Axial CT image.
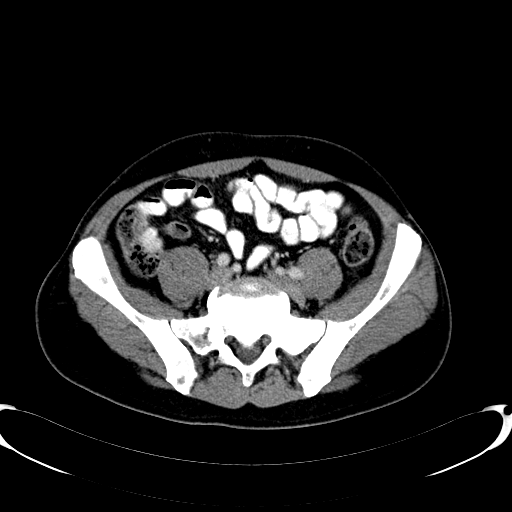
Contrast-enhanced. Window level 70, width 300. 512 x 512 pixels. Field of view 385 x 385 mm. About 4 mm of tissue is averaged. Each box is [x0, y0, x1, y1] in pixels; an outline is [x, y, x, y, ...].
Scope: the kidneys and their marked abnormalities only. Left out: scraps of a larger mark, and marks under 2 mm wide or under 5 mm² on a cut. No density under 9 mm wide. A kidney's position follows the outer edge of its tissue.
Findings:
The slice lies below the level of the kidneys, by roughly 6 cm; no kidney tissue is cut.